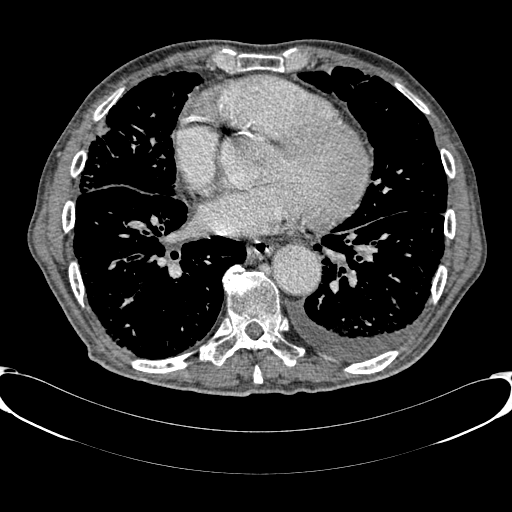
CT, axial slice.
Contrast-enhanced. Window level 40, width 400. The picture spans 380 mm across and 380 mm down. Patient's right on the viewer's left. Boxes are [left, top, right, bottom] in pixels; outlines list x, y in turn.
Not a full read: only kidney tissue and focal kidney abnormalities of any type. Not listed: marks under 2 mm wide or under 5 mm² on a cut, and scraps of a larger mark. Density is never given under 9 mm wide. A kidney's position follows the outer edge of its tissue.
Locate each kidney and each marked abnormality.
No kidney is on this slice, which lies roughly 9 cm above the level of the kidneys.